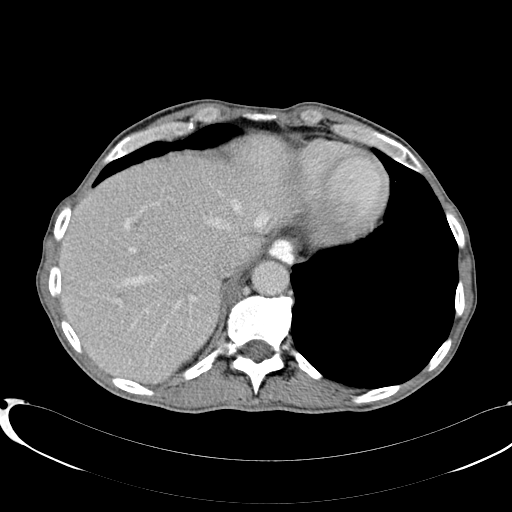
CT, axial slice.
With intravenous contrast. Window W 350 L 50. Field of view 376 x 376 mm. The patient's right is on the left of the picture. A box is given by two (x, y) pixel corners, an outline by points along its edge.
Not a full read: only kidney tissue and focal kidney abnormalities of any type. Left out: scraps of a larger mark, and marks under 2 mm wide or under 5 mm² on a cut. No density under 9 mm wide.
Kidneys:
No kidney is on this slice, which lies less than 3 cm above the level of the kidneys.